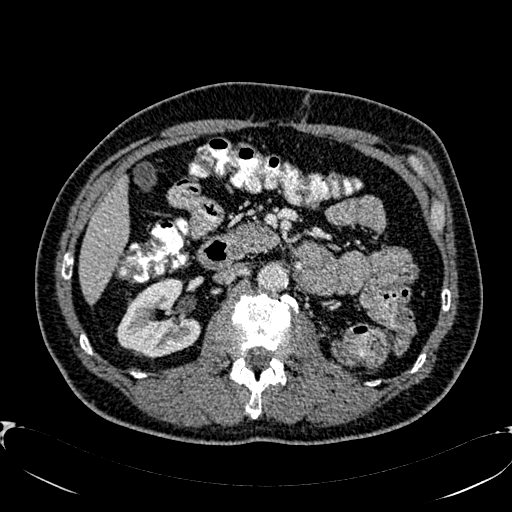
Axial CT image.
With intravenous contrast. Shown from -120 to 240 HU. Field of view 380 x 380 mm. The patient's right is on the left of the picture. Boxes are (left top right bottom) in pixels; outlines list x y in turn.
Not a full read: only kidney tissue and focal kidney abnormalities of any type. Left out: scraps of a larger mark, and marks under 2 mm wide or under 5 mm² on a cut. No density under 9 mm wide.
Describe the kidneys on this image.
Right kidney (116 278 201 358), cut through its mid portion. The left renal fossa holds no kidney.
No lesion is recorded in the right kidney on this cut.